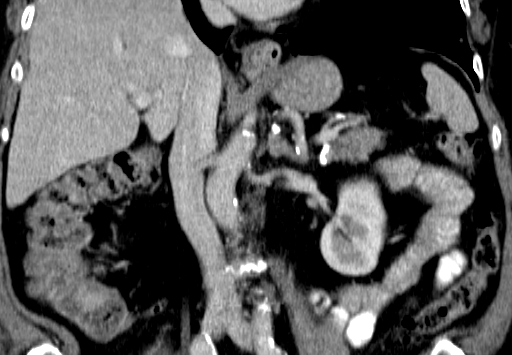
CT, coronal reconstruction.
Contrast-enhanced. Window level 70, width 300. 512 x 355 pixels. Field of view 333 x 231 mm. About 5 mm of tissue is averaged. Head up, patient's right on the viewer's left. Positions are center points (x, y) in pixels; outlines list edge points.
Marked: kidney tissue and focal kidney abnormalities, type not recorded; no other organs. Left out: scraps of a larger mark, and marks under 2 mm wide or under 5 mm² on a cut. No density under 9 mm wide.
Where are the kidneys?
The right kidney is not seen on this cut. Left kidney tissue: outline (362, 180) (371, 182) (376, 186) (386, 214) (383, 244) (376, 267) (372, 272) (363, 277) (345, 277) (336, 272) (326, 262) (320, 246) (321, 233) (327, 222) (330, 221) (332, 217) (336, 214) (339, 193) (342, 186) (348, 182) (357, 182).
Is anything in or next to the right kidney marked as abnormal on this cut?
No.
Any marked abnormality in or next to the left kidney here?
No. No focal abnormality is marked in the left kidney on this image.